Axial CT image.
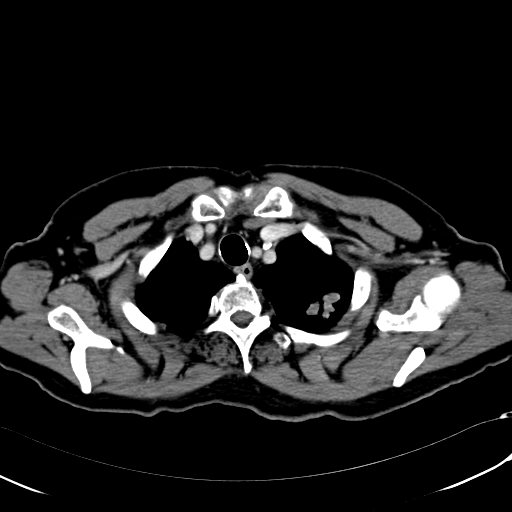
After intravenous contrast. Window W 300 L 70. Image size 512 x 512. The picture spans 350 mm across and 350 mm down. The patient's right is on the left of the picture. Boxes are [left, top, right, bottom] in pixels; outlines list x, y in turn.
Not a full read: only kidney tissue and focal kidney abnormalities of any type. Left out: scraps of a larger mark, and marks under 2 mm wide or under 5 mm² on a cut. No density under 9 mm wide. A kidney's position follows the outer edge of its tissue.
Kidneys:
The slice lies above the level of the kidneys, by roughly 25 cm; no kidney tissue is cut.